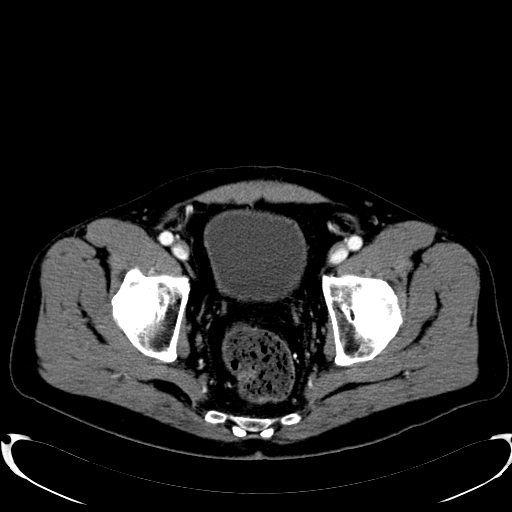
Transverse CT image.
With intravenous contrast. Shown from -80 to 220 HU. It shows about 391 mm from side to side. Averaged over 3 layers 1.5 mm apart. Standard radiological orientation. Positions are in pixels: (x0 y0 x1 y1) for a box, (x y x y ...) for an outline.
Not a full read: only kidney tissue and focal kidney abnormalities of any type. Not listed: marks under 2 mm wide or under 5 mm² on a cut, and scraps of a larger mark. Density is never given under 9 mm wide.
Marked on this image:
No kidney is on this slice, which lies about 14 cm below the level of the kidney.